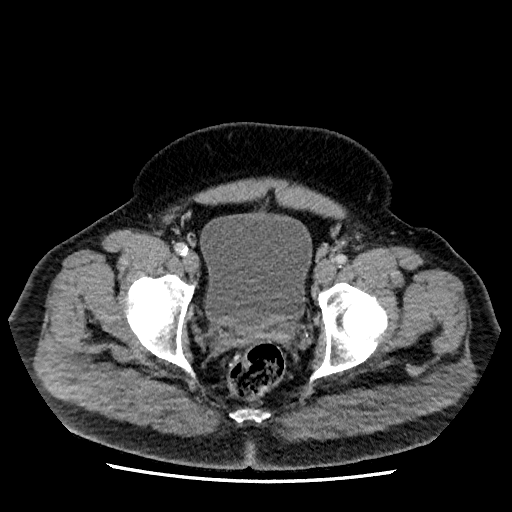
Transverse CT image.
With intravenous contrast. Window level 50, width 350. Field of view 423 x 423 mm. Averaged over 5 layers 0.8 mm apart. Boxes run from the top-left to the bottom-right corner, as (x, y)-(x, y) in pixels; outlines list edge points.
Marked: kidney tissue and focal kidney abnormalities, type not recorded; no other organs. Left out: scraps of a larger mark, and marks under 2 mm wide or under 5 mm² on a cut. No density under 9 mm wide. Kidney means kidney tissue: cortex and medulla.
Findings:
The slice lies below the level of the kidneys, by roughly 12 cm; no kidney tissue is cut.